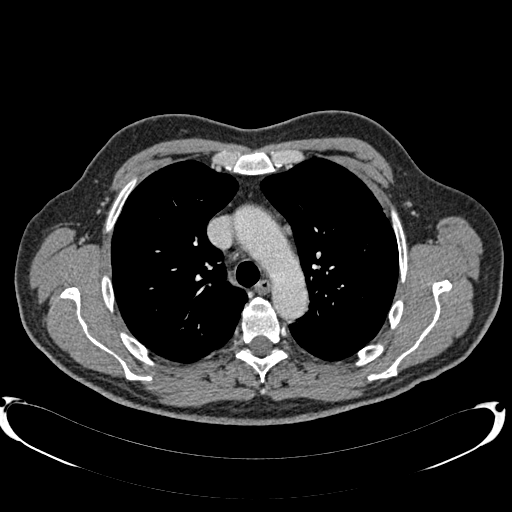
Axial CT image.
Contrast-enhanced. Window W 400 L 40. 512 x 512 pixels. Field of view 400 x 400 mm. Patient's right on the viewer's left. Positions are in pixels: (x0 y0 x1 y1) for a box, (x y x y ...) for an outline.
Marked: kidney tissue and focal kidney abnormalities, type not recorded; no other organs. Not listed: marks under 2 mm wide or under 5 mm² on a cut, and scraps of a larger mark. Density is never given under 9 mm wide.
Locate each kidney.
No kidney is on this slice, which lies about 17 cm above the level of the kidneys.
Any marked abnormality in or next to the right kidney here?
No.
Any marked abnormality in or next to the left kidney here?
No.